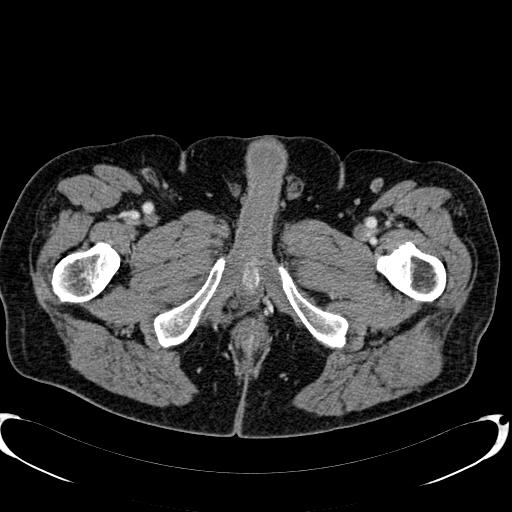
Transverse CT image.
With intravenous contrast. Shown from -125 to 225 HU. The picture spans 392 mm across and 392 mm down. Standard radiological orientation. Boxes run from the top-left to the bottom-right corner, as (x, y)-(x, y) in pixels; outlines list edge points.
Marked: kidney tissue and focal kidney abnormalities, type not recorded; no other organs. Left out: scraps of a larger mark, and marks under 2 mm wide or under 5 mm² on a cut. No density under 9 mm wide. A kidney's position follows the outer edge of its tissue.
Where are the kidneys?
No kidney is on this slice, which lies about 20 cm below the level of the kidneys.
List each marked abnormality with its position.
None.